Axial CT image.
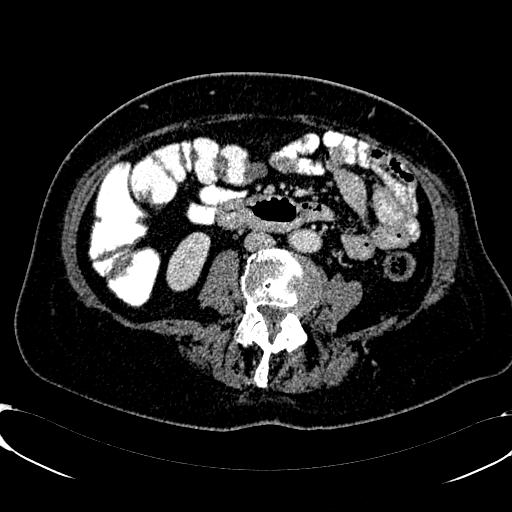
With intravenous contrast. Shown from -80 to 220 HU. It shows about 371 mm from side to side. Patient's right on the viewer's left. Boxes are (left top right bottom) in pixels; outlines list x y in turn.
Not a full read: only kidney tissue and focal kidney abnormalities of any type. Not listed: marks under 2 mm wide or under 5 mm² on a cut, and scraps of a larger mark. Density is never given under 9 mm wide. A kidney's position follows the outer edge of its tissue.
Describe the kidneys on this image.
Right kidney tissue: outline (199 231 208 234 211 239 210 252 203 267 200 279 191 290 183 293 174 293 168 288 165 279 165 273 169 261 180 242 188 234); the slice crosses its lower pole. No left kidney on this image.
No focal abnormality is recorded in the right kidney on this cut.